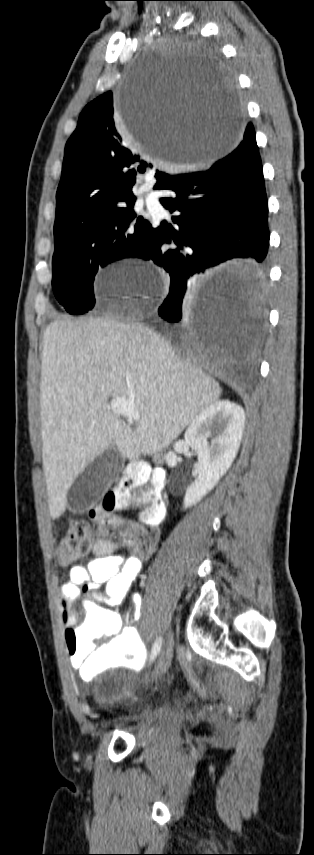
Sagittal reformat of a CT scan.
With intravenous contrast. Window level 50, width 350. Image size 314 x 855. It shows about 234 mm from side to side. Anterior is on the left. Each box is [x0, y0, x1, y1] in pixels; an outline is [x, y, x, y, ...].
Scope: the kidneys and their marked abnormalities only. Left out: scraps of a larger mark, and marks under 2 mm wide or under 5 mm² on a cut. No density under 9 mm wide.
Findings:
The right renal parenchyma is at [181, 397, 247, 510].
No focal abnormality is marked in the right kidney on this image.